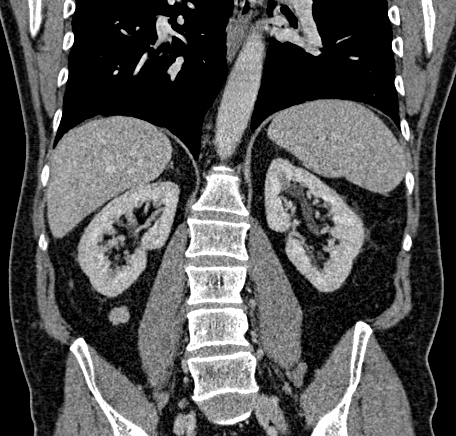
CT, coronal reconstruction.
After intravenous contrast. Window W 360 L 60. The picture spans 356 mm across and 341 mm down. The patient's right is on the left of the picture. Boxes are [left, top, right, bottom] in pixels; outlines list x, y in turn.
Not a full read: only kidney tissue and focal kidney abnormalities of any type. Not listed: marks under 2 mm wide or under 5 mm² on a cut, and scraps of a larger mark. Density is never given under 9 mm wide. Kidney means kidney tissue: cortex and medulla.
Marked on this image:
Right kidney tissue: [76, 180, 181, 299]. Left kidney [263, 156, 366, 294].
No focal abnormality is marked in either kidney on this image.